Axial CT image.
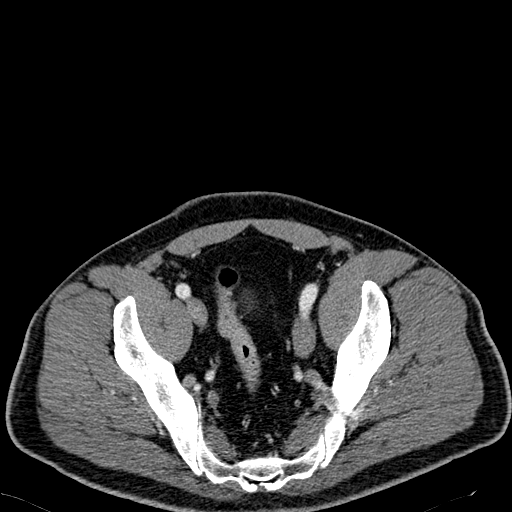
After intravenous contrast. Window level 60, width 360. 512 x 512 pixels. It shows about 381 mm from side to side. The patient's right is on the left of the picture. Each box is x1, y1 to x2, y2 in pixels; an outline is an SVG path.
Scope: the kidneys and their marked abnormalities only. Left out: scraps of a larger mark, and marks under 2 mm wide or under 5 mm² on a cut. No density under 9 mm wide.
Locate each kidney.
This slice is about 14 cm below the level of the kidneys and shows no kidney.
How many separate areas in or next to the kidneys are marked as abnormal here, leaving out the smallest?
None.